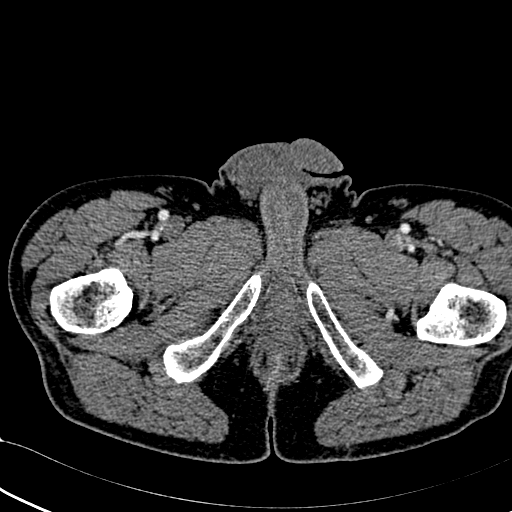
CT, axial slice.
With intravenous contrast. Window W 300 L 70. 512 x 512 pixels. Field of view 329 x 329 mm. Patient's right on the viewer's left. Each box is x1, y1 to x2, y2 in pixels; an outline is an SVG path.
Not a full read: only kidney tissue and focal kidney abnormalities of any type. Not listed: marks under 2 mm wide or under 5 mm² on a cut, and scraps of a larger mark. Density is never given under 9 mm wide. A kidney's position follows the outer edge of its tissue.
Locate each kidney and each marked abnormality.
No kidney is on this slice, which lies about 24 cm below the level of the kidney.